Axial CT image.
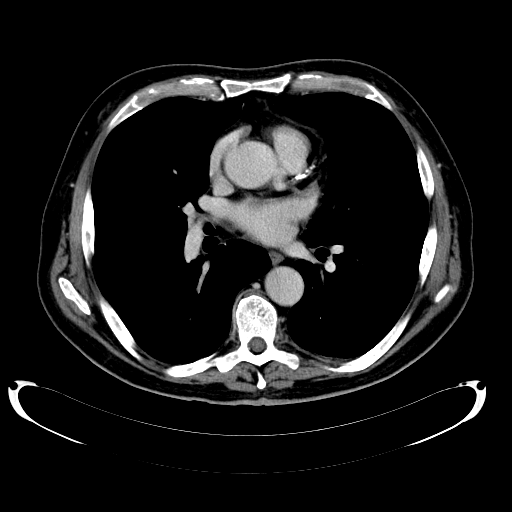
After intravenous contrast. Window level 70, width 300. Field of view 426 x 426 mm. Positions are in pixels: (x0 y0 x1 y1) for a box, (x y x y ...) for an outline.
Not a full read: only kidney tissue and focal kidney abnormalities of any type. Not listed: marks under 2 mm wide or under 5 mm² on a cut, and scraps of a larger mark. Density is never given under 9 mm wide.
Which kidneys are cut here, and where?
No kidney is on this slice, which lies roughly 12 cm above the level of the kidneys.
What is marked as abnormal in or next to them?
None.